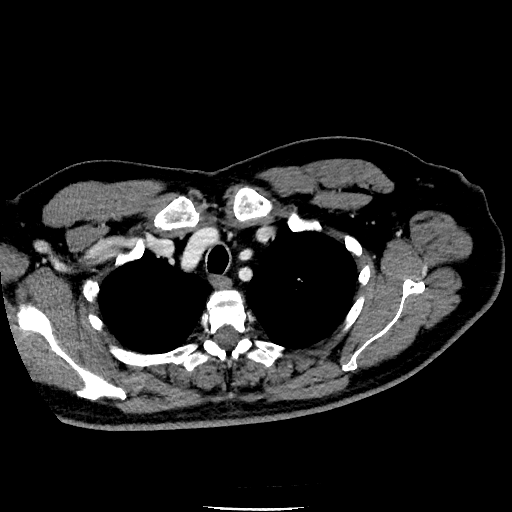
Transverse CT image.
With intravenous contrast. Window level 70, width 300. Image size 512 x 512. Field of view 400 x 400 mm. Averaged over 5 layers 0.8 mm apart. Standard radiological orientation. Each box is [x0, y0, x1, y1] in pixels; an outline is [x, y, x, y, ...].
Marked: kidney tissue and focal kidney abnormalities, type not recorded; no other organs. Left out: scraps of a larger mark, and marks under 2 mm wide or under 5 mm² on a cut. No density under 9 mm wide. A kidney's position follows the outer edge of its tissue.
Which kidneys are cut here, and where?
No kidney is on this slice, which lies about 21 cm above the level of the kidney.
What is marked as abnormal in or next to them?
None.